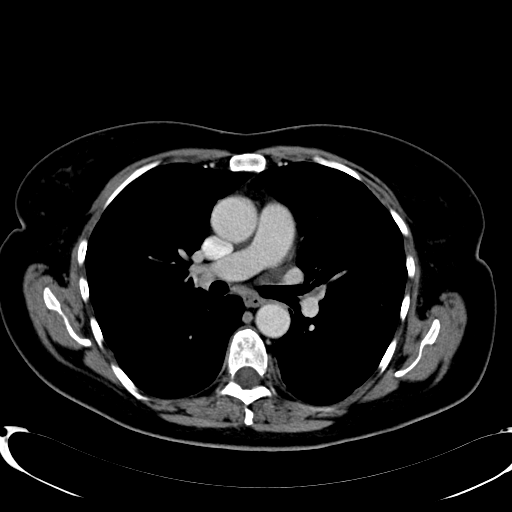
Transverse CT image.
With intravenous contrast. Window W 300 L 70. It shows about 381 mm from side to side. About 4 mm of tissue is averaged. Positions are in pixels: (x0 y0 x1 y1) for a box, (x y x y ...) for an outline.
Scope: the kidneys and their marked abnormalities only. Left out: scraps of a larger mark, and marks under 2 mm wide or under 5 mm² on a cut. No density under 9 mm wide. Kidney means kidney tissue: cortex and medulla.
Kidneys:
This slice is roughly 14 cm above the level of the kidneys and shows no kidney.